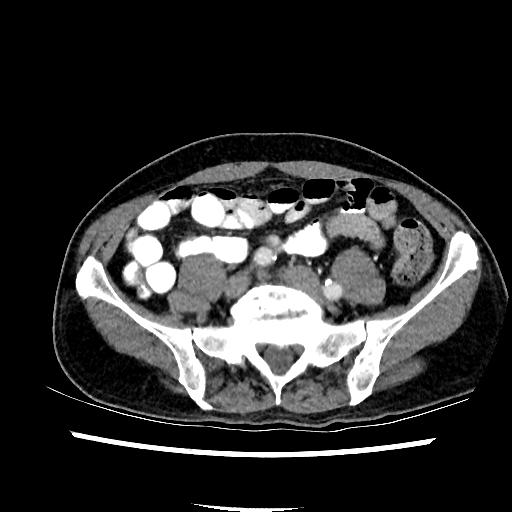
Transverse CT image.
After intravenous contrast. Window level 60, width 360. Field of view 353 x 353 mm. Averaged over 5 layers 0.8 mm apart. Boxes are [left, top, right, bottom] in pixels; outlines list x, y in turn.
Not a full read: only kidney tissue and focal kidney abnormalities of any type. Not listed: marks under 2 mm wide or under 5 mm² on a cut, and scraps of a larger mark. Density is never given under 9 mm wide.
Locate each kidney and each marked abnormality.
No kidney is on this slice, which lies roughly 7 cm below the level of the kidneys.